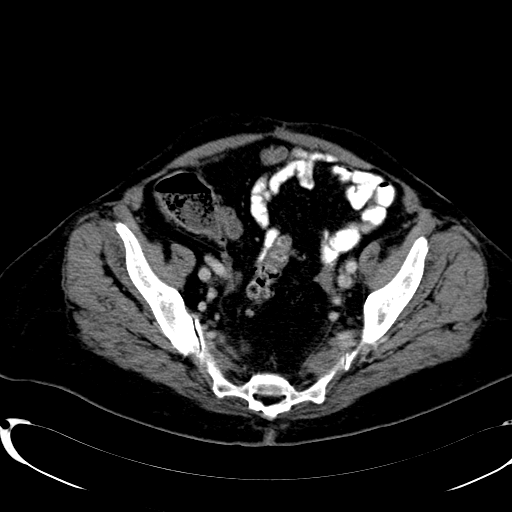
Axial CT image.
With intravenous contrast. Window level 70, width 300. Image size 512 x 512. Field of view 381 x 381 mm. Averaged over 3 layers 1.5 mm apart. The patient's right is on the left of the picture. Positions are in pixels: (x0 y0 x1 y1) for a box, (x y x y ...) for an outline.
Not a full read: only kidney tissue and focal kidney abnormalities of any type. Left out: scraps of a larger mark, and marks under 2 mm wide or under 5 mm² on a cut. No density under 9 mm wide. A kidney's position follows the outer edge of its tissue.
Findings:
This slice is roughly 9 cm below the level of the kidneys and shows no kidney.